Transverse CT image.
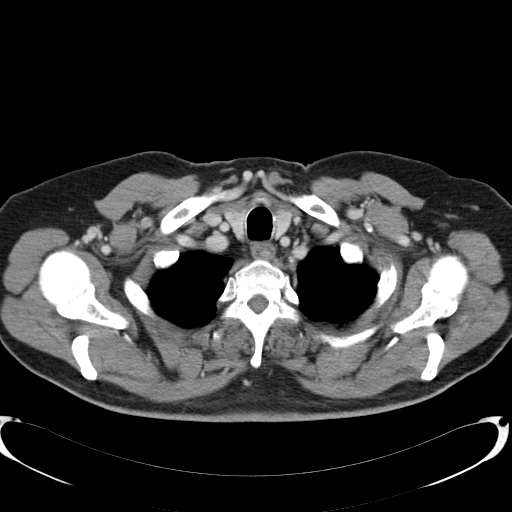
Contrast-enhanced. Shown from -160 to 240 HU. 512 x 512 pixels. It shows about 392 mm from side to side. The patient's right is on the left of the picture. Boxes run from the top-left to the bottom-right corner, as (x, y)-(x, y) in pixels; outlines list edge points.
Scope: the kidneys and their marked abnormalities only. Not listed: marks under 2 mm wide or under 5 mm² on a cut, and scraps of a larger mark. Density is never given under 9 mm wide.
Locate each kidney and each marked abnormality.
No kidney is on this slice, which lies roughly 26 cm above the level of the kidneys.